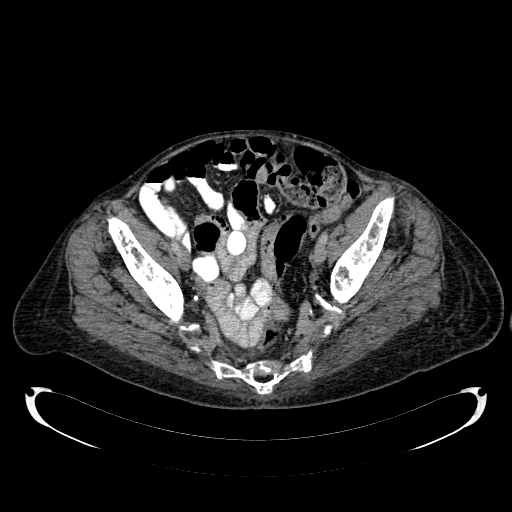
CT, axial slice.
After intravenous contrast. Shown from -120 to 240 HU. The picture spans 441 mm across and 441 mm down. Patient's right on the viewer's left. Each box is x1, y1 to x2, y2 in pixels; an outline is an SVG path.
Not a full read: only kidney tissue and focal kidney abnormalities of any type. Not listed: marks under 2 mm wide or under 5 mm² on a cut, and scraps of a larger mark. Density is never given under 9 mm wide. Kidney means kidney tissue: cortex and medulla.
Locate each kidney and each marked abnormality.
The slice lies below the level of the kidneys, by roughly 6 cm; no kidney tissue is cut.